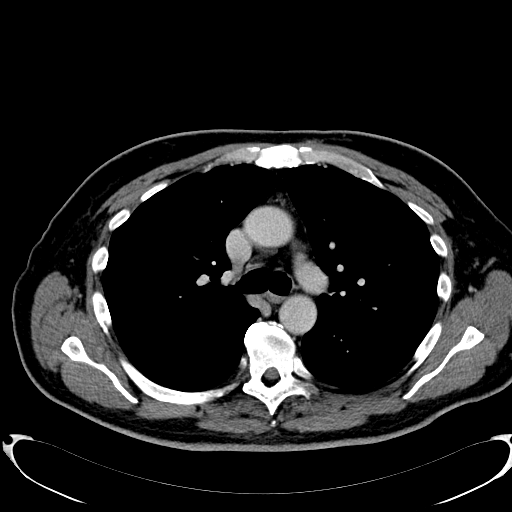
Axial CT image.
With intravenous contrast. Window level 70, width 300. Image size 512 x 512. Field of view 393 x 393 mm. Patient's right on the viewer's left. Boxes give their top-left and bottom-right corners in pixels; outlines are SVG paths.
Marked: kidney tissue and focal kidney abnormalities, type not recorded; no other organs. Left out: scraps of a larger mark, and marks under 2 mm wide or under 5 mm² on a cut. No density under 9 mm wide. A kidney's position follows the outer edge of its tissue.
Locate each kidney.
No kidney is on this slice, which lies about 20 cm above the level of the kidneys.
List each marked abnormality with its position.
None.